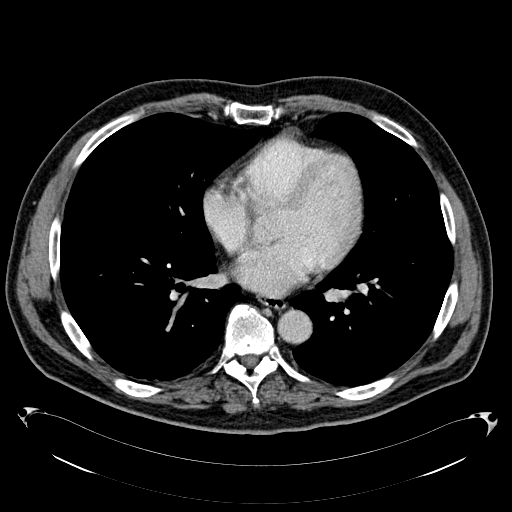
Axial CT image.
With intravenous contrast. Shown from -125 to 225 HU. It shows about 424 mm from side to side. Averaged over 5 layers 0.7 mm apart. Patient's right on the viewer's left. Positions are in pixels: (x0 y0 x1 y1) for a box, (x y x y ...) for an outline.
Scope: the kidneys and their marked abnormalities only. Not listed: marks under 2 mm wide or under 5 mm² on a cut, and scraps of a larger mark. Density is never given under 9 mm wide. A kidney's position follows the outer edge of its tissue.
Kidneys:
No kidney is on this slice, which lies roughly 11 cm above the level of the kidney.